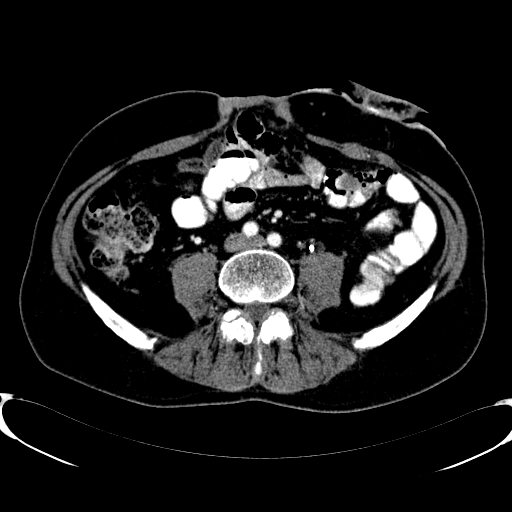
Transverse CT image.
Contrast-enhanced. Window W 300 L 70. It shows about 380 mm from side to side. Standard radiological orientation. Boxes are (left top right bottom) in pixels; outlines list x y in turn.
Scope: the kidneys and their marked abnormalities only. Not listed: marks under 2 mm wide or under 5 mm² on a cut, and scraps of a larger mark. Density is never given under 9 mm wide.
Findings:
This slice is roughly 4 cm below the level of the kidneys and shows no kidney.